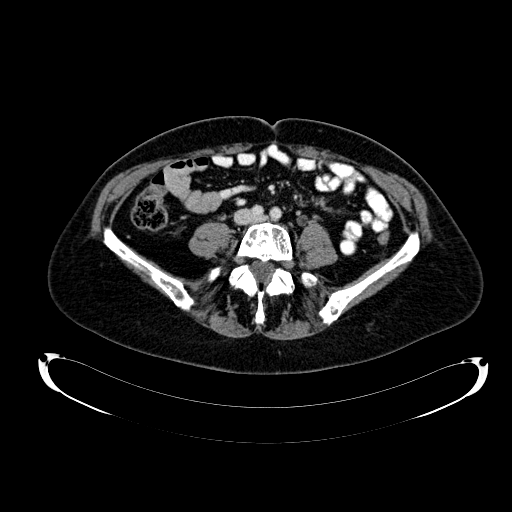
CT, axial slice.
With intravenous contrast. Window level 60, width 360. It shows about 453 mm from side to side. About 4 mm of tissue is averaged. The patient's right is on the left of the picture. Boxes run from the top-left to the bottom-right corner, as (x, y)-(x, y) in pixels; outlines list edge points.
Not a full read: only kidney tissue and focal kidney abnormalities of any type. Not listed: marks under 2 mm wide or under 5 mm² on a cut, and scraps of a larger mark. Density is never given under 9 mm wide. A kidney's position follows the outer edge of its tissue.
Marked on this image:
The slice lies below the level of the kidneys, by less than 3 cm; no kidney tissue is cut.